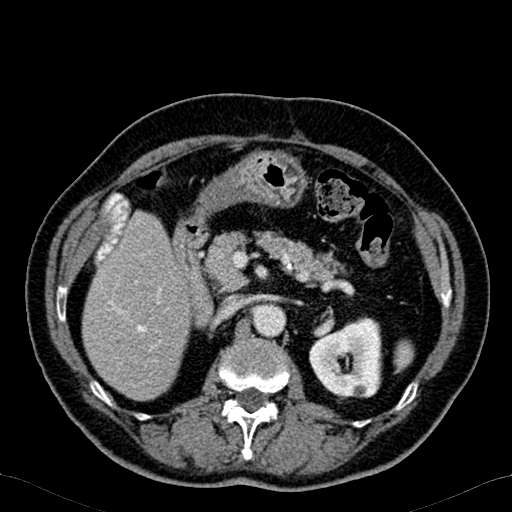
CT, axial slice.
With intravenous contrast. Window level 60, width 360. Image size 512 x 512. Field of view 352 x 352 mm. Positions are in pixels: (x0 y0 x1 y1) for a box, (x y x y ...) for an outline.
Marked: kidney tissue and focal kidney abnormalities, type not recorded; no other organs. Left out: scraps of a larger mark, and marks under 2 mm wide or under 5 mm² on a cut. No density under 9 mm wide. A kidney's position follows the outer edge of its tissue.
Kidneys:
The right kidney is absent. Left kidney (308 317 383 399), cut through its upper third.
| Finding | Site and notes | Size | Density | Location |
|---|---|---|---|---|
| focal lesion, left kidney | posterior part | 0.9 x 0.8 cm | - | (352 385 366 397) |